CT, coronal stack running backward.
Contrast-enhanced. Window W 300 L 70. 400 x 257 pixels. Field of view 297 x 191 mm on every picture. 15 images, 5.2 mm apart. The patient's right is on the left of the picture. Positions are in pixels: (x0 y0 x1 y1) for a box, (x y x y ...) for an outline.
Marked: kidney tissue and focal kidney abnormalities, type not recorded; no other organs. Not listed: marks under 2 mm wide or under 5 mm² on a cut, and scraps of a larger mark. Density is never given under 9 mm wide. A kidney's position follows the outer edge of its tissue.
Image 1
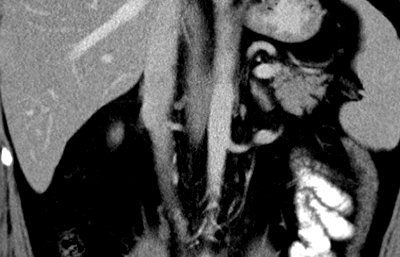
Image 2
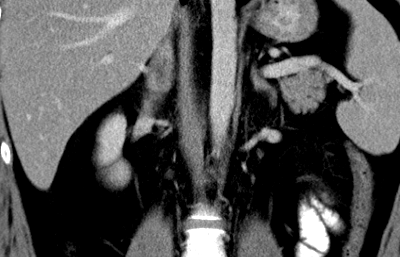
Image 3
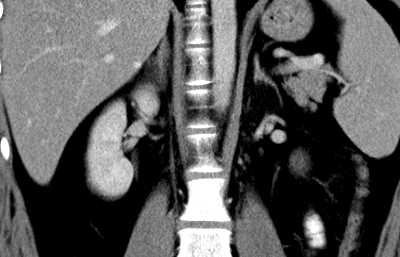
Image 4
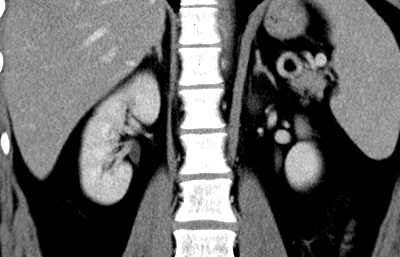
Right kidney: first seen on image 2. Left kidney: first seen on image 3. Images 1 to 4: no focal lesion recorded.
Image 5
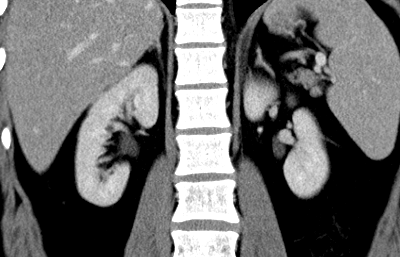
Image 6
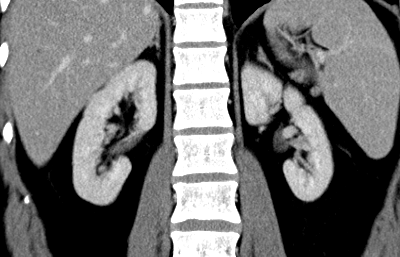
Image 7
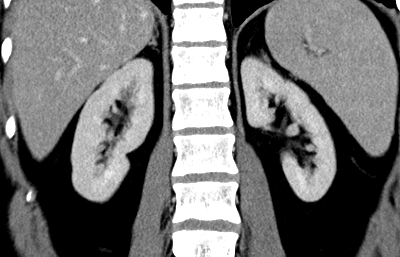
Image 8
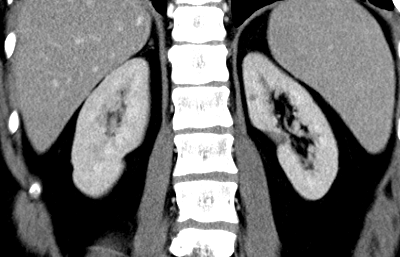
On image 7, right kidney (69 55 156 204) and left kidney (239 56 338 205). The left kidney shows a focal lesion that goes on past image 8.
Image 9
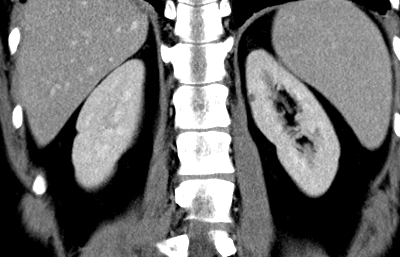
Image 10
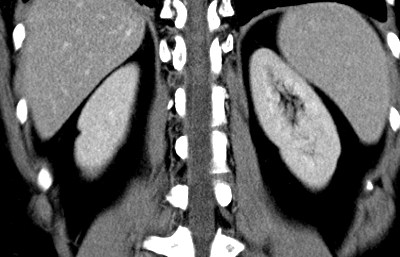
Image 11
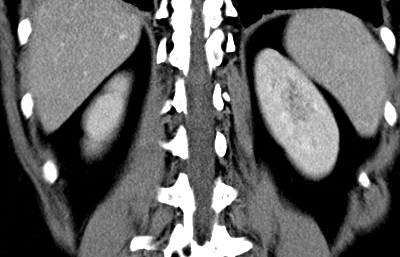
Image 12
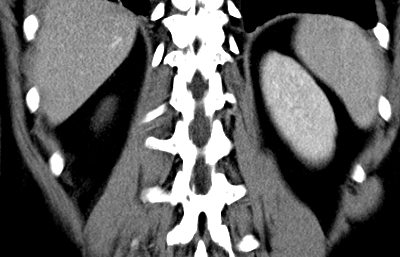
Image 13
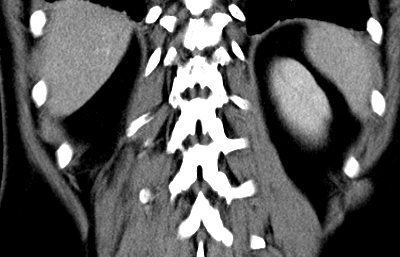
On image 11, right kidney (82 74 131 155) and left kidney (253 46 341 178). Focal lesion of the left kidney, medial upper third, 6 x 6 mm, on images 8 to 9, widest on image 9 at (247 93 256 103). The right kidney ends on image 11.
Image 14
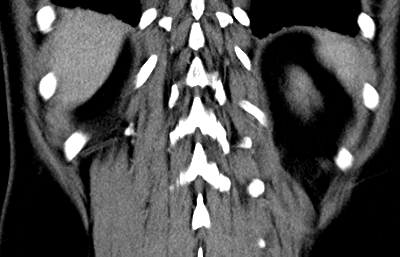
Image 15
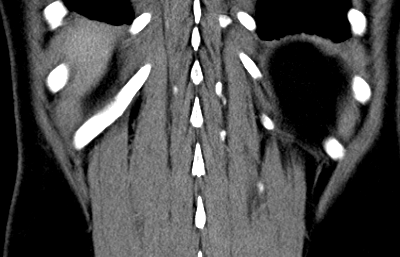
Images 14 to 15: no focal lesion recorded. The left kidney ends on image 14.
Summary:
Right kidney: about 11.5 cm long, about 130 mL of kidney tissue, no marked focal lesions.
The left kidney measures about 12 cm from pole to pole (tissue volume about 150 mL), with one marked focal lesion.